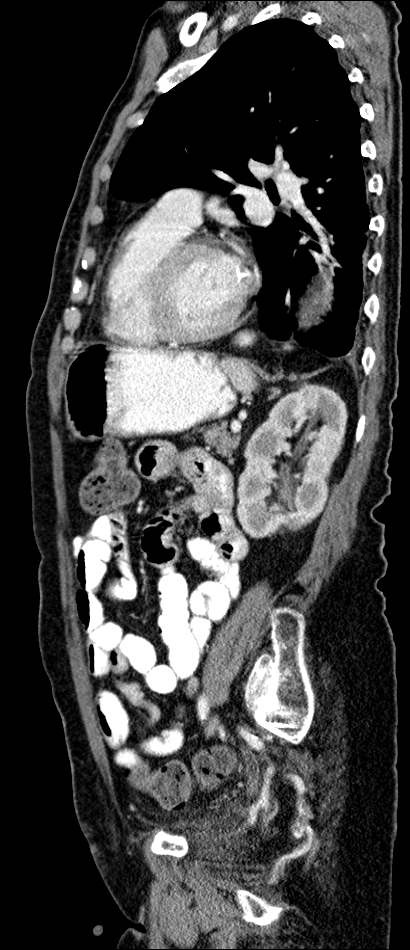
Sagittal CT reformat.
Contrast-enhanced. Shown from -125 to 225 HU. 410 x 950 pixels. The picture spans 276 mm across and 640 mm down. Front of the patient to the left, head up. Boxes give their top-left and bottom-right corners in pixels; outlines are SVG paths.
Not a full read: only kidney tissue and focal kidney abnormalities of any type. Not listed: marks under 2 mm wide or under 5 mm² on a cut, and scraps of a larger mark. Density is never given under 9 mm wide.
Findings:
Left kidney x1=235 y1=382 x2=349 y2=540.
Abnormality of the left kidney, at x1=254 y1=525 x2=262 y2=533; seen only at its margin on this cut.